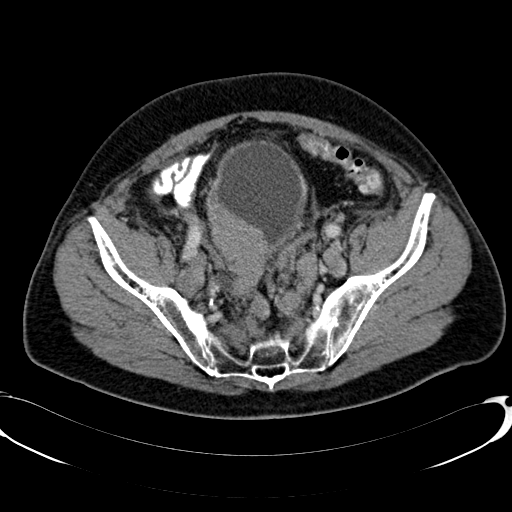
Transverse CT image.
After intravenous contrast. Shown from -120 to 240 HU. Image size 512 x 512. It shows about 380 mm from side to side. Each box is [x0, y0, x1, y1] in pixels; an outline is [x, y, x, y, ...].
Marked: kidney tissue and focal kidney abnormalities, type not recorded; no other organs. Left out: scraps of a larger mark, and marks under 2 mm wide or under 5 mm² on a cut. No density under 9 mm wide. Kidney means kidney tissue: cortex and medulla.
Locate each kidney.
The slice lies below the level of the kidneys, by roughly 11 cm; no kidney tissue is cut.
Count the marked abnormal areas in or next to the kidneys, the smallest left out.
None.